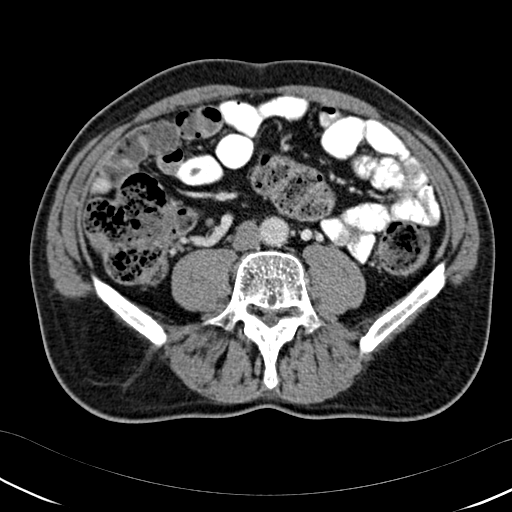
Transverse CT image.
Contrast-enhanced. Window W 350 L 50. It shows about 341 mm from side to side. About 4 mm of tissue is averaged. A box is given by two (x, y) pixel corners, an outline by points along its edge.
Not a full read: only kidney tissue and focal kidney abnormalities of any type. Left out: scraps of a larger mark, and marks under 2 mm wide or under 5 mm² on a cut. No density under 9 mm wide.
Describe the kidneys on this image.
The slice lies below the level of the kidneys, by about 3 cm; no kidney tissue is cut.